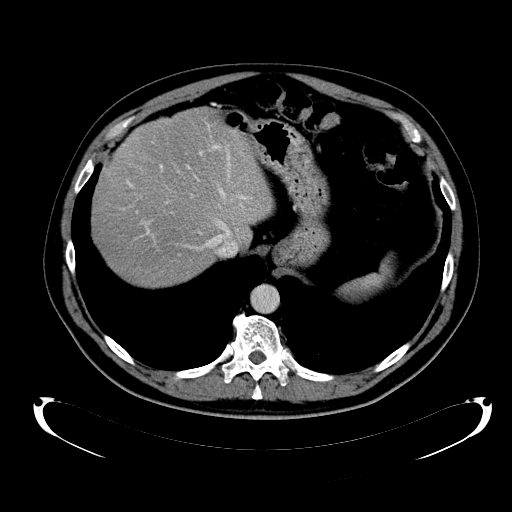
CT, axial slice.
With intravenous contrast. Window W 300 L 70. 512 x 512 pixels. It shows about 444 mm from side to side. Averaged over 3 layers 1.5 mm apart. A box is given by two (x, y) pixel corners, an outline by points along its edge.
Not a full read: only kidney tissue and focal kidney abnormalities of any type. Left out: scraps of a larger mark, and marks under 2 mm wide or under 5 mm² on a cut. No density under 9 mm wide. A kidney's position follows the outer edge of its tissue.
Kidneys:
No kidney is on this slice, which lies roughly 6 cm above the level of the kidneys.